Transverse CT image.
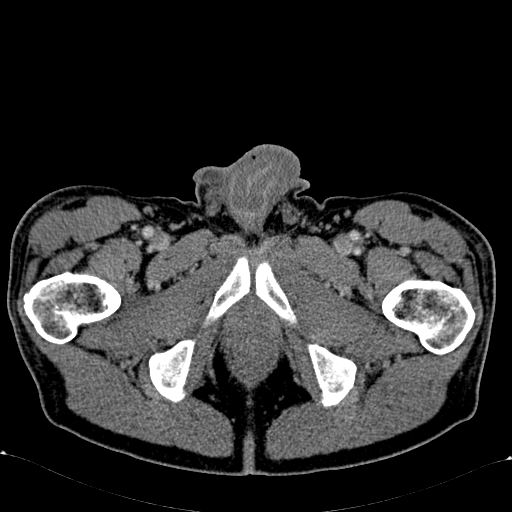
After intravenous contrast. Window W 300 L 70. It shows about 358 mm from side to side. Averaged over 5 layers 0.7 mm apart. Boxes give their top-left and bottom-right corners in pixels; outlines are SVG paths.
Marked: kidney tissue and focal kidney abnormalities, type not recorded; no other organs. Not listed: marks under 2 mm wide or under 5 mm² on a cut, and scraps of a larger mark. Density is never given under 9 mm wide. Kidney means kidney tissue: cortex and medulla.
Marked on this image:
This slice is about 21 cm below the level of the kidney and shows no kidney.